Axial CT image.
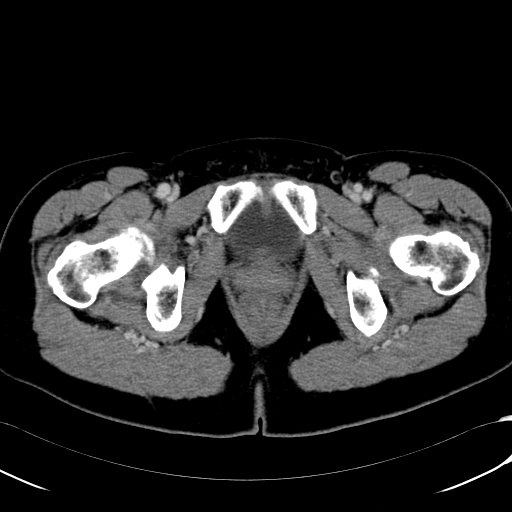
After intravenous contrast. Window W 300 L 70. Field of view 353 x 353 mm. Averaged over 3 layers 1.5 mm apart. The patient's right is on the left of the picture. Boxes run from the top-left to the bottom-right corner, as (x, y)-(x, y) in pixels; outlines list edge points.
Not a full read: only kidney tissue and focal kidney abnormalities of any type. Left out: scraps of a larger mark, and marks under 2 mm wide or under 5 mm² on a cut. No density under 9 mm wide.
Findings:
The slice lies below the level of the kidneys, by roughly 19 cm; no kidney tissue is cut.